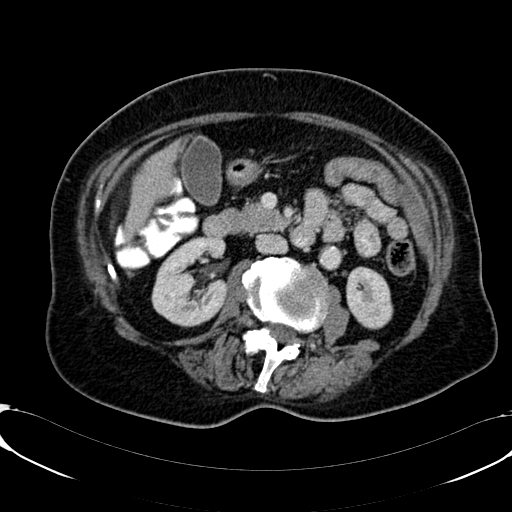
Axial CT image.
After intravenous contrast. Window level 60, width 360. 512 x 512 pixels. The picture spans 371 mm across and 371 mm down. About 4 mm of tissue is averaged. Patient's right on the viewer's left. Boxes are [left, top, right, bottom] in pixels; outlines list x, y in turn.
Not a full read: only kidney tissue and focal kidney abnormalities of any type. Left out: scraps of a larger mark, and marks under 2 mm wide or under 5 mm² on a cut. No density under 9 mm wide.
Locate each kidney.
Right kidney [149, 235, 229, 329], at the level of its mid portion. Left kidney [344, 265, 395, 331], cut through its lower pole.
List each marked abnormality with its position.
No abnormality is recorded in either kidney on this cut.